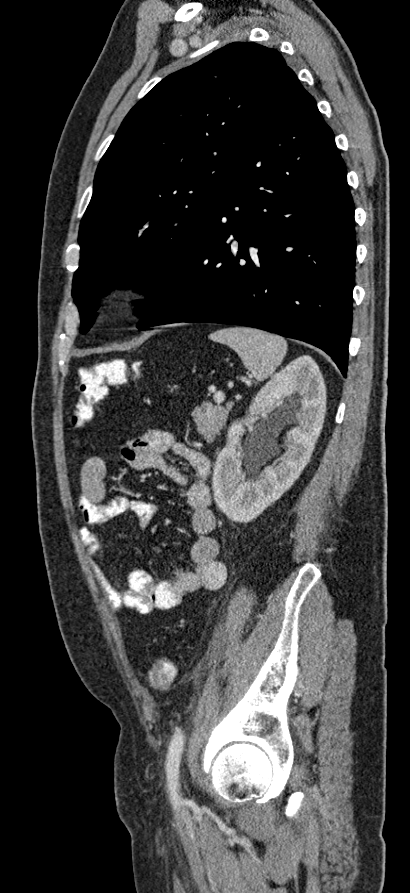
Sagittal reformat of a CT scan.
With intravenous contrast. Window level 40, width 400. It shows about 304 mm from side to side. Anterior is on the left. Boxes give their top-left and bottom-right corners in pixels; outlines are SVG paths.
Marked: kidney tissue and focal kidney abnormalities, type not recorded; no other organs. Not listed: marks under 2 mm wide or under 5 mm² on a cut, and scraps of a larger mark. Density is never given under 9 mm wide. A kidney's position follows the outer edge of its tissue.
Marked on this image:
Left kidney tissue: x1=210 y1=354 x2=328 y2=526.
No focal lesion is recorded in the left kidney on this cut.